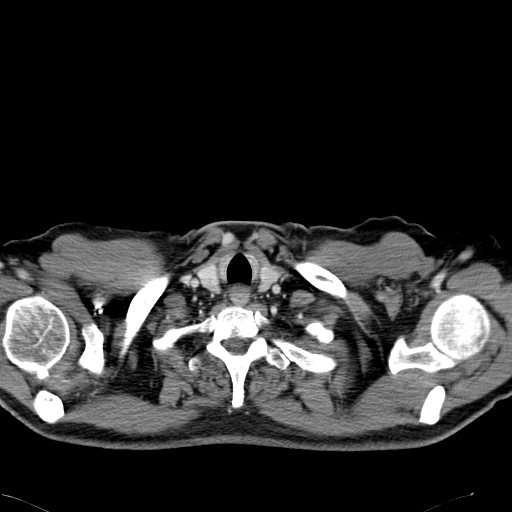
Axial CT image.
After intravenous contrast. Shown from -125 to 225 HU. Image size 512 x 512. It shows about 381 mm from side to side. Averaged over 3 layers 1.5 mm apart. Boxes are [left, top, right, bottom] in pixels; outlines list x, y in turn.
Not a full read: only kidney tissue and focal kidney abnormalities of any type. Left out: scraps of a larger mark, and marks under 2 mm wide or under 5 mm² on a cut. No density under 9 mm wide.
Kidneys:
This slice is about 26 cm above the level of the kidneys and shows no kidney.